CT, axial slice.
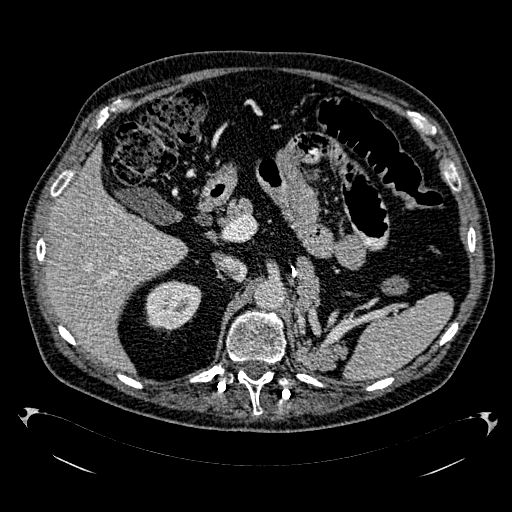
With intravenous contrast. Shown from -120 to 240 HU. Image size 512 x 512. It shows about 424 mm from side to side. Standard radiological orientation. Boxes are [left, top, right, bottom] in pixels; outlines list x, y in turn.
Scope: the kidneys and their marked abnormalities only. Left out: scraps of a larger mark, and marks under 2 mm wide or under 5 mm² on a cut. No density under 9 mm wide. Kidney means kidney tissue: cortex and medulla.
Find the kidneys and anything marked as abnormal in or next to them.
Right kidney tissue: outline [171, 282, 184, 283, 197, 287, 200, 290, 201, 300, 192, 318, 185, 324, 177, 329, 159, 328, 152, 325, 149, 322, 147, 316, 148, 296, 159, 285]; the slice crosses its upper pole. No left kidney on this image.
No focal abnormality is marked in the right kidney on this image.